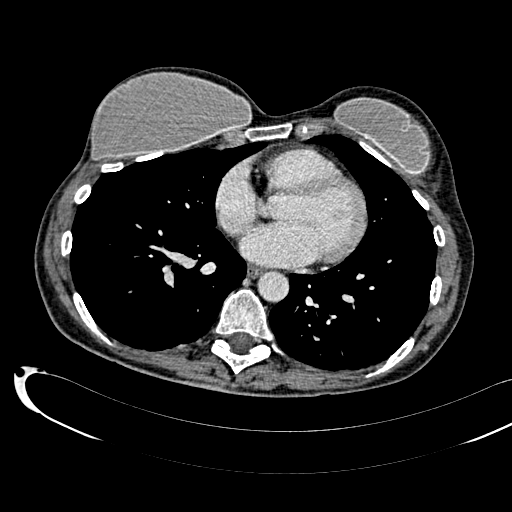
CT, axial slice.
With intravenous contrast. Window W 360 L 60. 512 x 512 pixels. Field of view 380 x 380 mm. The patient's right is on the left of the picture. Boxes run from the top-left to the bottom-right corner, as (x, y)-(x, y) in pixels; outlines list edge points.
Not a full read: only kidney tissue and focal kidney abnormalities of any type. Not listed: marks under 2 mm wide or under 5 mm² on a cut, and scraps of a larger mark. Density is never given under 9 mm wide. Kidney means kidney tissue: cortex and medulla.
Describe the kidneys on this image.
The slice lies above the level of the kidneys, by about 8 cm; no kidney tissue is cut.